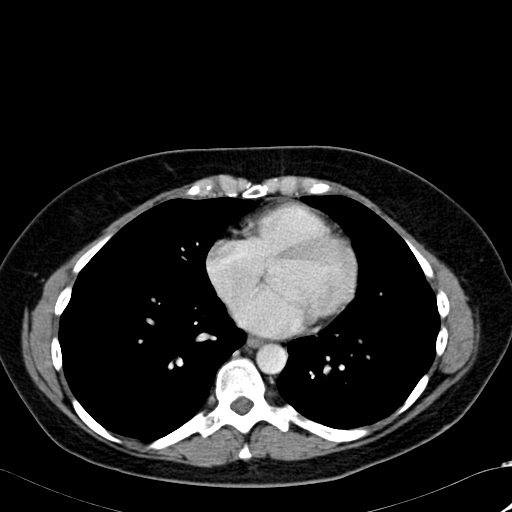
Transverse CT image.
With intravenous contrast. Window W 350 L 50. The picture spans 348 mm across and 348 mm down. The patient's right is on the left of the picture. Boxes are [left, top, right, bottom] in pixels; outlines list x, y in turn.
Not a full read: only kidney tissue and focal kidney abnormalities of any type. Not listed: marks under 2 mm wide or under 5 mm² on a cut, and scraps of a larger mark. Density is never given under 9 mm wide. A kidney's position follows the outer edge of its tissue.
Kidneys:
No kidney is on this slice, which lies roughly 9 cm above the level of the kidneys.